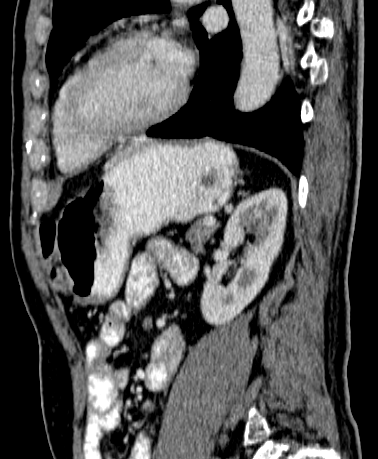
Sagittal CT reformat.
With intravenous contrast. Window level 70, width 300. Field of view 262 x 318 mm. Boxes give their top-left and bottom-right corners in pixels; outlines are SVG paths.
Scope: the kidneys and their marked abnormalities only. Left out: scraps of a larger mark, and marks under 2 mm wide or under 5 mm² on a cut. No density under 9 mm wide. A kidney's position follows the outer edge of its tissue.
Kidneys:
The left renal parenchyma is at x1=197 y1=186 x2=289 y2=327.
No focal abnormality is recorded in the left kidney on this cut.